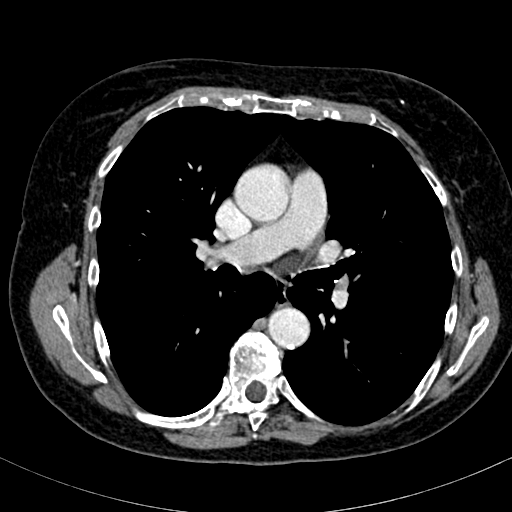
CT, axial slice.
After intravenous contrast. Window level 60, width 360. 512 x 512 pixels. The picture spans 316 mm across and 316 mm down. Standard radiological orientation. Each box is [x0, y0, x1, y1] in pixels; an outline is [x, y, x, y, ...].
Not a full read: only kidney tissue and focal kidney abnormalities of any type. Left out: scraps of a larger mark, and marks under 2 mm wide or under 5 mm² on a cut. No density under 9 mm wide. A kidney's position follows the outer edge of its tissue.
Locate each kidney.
This slice is roughly 8 cm above the level of the kidneys and shows no kidney.
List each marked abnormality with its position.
None.